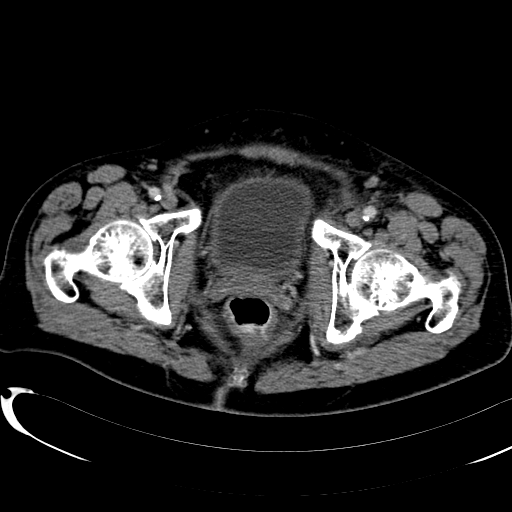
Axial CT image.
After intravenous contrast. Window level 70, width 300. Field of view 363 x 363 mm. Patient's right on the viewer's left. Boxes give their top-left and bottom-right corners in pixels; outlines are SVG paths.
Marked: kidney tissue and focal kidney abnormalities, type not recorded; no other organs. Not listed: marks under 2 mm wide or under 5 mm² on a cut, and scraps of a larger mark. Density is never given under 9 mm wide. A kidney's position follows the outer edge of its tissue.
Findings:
No kidney is on this slice, which lies about 13 cm below the level of the kidneys.